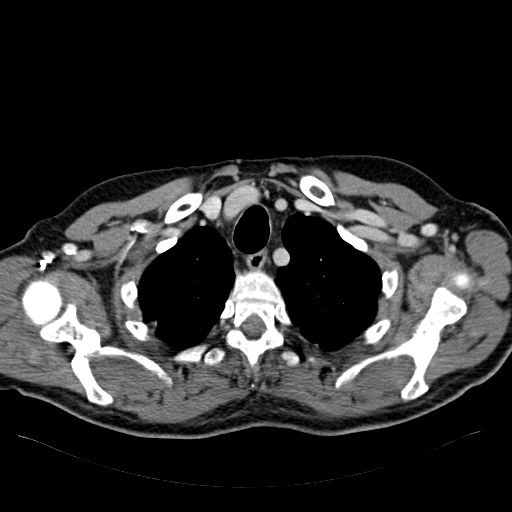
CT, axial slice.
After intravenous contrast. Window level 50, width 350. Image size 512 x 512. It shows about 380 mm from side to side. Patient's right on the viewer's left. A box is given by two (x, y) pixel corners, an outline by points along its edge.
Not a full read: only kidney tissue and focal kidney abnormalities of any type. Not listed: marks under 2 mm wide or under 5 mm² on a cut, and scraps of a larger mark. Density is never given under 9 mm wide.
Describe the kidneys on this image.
No kidney is on this slice, which lies roughly 24 cm above the level of the kidneys.